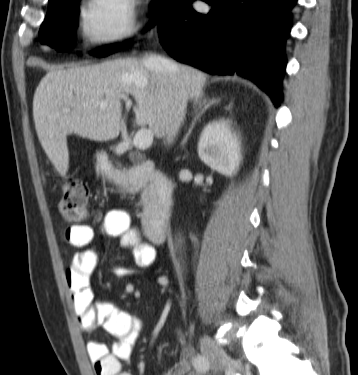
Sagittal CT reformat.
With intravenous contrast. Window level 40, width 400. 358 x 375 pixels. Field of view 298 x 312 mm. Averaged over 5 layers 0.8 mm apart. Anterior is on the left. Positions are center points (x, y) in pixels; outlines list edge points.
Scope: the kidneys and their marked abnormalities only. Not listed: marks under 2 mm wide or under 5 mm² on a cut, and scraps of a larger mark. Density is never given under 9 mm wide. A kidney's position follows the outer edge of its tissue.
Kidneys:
Right kidney tissue: outline (218, 119) (228, 119) (231, 121) (231, 130) (237, 135) (239, 141) (243, 146) (241, 151) (240, 168) (232, 176) (222, 175) (208, 166) (198, 156) (199, 140) (205, 126) (207, 123).
No abnormality is recorded in the right kidney on this cut.